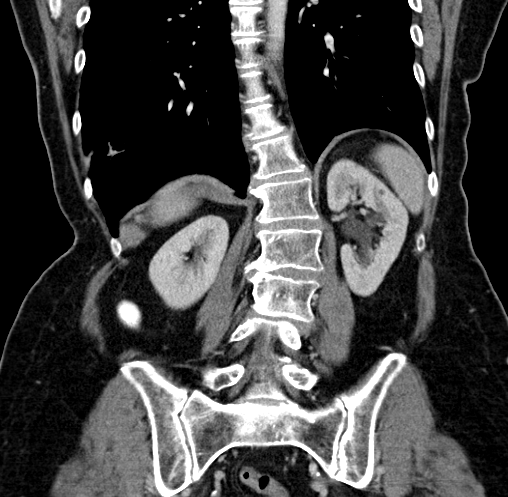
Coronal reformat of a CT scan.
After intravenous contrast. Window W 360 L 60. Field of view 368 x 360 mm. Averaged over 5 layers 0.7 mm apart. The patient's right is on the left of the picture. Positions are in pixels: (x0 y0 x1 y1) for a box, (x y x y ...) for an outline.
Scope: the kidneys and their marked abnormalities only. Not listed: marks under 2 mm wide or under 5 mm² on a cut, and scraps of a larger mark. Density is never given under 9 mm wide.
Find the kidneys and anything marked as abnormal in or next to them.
The right renal parenchyma is at (146 213 231 311). Left kidney (324 157 411 299).
Lesion of the left kidney, at (379 189 385 196); under 5 mm on this cut.
No focal abnormality is marked in the right kidney on this image.